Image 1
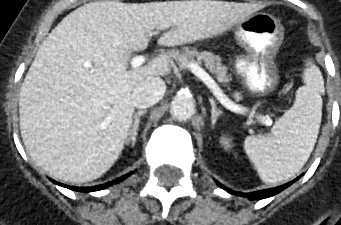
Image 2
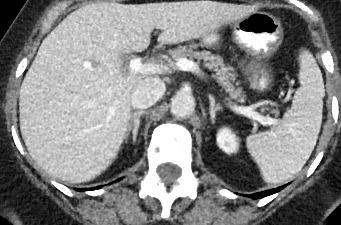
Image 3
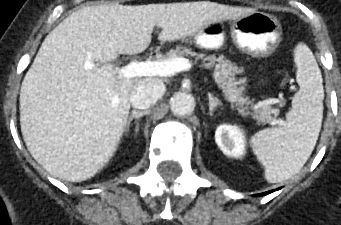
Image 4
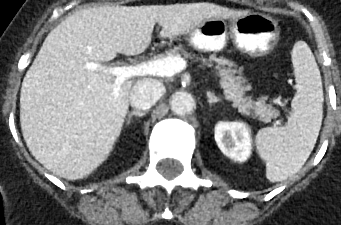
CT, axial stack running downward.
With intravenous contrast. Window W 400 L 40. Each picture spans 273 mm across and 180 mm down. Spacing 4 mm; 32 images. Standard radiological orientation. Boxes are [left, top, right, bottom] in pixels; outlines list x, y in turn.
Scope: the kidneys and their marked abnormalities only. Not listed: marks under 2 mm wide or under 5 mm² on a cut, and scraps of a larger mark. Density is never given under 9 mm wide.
Left kidney: first seen on image 2. No lesion is marked on images 1 to 4.
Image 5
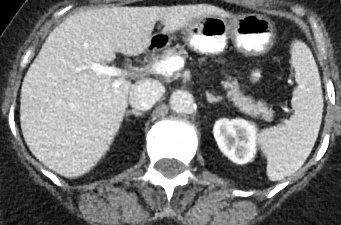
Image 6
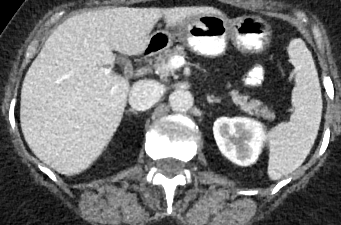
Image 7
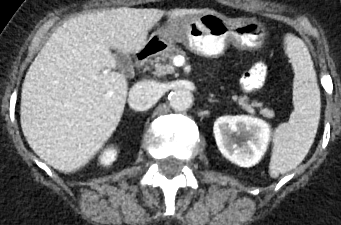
The right kidney comes into view on image 7. On image 7, right kidney [98, 145, 119, 168] and left kidney [211, 114, 273, 169].
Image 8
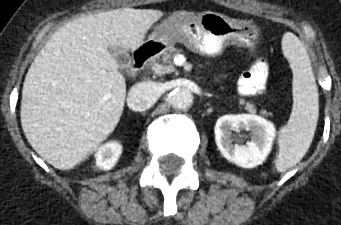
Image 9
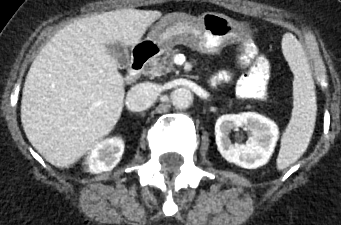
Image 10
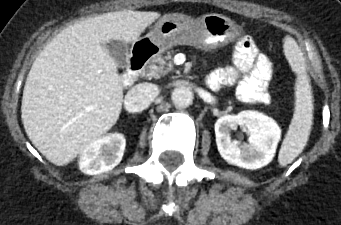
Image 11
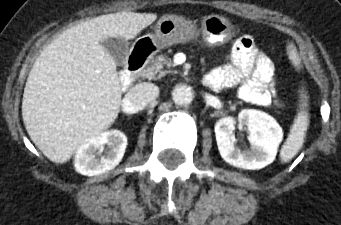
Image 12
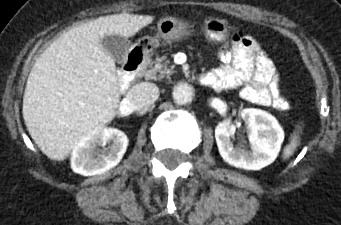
On image 11, right kidney [72, 128, 129, 178] and left kidney [213, 108, 284, 172]. 8 mm lesion of the right kidney, posterolateral upper pole, seen on image 9, [81, 163, 91, 173].
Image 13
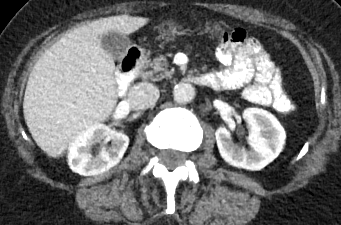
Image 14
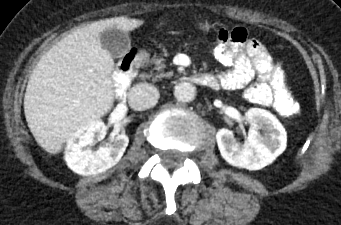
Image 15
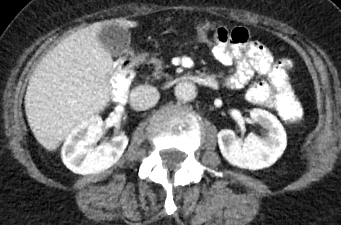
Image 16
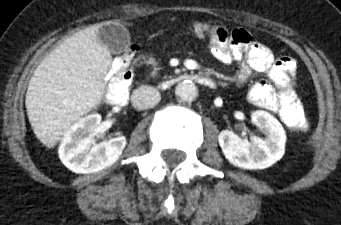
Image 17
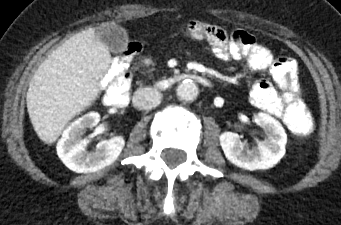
Image 14: right kidney [63, 118, 131, 178] and left kidney [214, 106, 289, 172]. Images 13 to 17: no lesion recorded.
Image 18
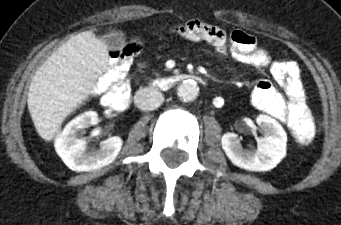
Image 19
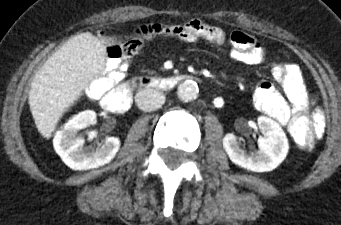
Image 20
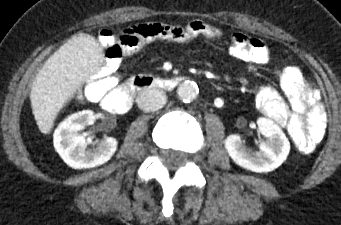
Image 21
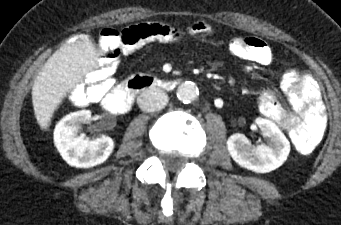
Image 21: right kidney [51, 108, 117, 170] and left kidney [225, 116, 292, 175]. Lesion of the right kidney, anterolateral mid portion, 5 mm, on image 19 at [57, 126, 65, 132].
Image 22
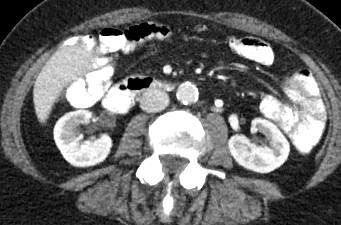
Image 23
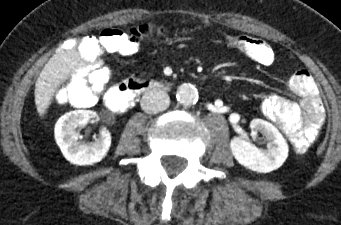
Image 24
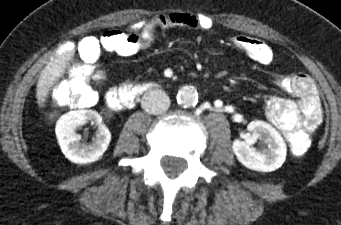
Image 22: right kidney [51, 108, 114, 169] and left kidney [227, 116, 292, 175].
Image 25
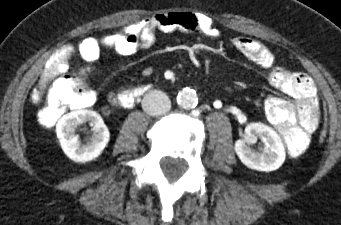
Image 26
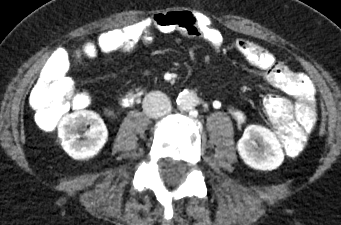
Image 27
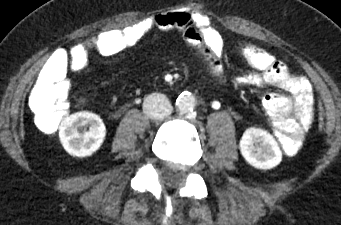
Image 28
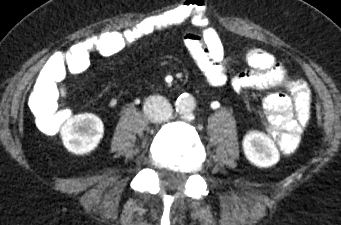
Image 27: right kidney [57, 110, 108, 159] and left kidney [238, 126, 283, 171]. Lesion of the right kidney, lateral lower pole, 7 mm, seen from image 25 to 26; on image 26 it is at [55, 136, 63, 147].
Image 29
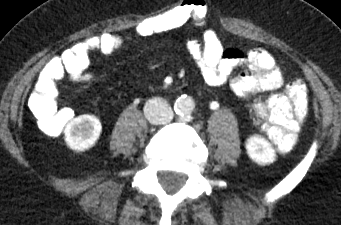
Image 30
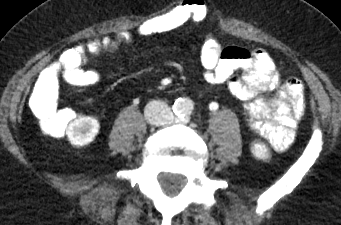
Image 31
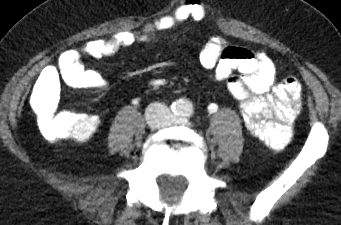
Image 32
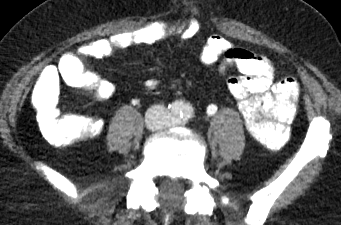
On image 29, right kidney [62, 113, 103, 153] and left kidney [244, 134, 278, 167]. Images 29 to 32: no lesion recorded. Left kidney: last seen on image 30. The right kidney ends on image 31.
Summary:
The right kidney measures about 11 cm from pole to pole (tissue volume about 110 mL), with three marked lesions seen on these images.
The left kidney measures about 12.5 cm from pole to pole (tissue volume about 140 mL), with no marked lesions.